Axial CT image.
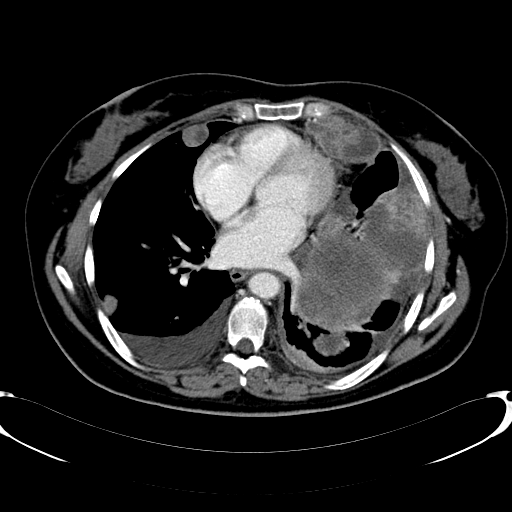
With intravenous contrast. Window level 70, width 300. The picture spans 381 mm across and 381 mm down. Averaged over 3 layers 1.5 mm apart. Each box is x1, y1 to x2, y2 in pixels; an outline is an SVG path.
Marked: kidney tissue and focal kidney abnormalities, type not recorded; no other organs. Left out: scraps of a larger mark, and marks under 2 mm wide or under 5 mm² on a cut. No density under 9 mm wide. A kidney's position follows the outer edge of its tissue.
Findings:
This slice is about 9 cm above the level of the kidneys and shows no kidney.